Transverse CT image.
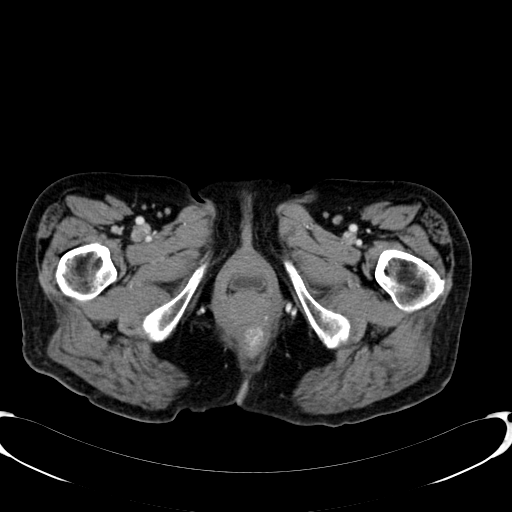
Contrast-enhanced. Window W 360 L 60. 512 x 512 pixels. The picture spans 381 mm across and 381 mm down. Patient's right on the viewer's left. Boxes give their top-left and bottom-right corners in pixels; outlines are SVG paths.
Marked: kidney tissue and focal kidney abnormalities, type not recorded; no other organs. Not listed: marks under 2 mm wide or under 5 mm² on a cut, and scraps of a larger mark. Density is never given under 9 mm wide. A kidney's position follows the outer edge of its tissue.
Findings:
No kidney is on this slice, which lies about 19 cm below the level of the kidney.